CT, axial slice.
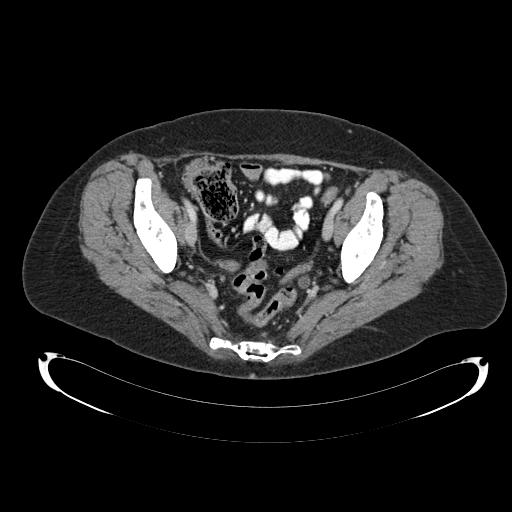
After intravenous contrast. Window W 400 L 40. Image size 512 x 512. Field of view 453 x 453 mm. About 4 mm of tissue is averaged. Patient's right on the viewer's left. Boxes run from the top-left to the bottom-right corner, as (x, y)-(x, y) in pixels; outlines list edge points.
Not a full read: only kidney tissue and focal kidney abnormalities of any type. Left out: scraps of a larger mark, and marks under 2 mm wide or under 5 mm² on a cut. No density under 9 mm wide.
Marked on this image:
No kidney is on this slice, which lies roughly 11 cm below the level of the kidneys.